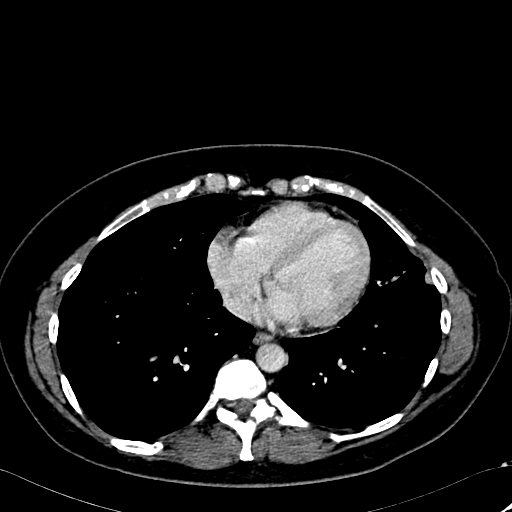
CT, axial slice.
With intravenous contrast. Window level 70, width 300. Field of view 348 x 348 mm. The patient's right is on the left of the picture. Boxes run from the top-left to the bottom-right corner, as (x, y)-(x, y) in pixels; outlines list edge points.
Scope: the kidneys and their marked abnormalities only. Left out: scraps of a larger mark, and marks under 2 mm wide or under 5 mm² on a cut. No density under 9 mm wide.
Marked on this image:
No kidney is on this slice, which lies about 7 cm above the level of the kidneys.